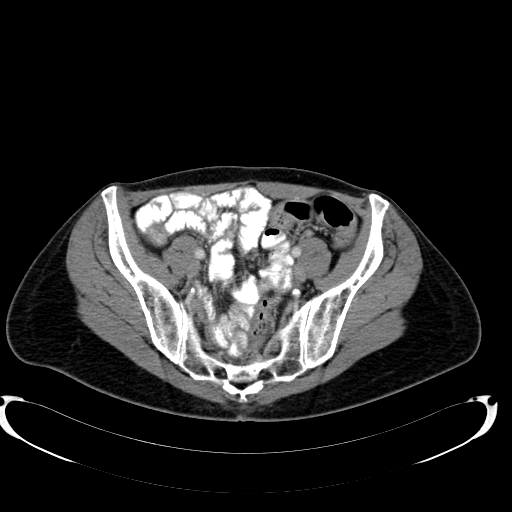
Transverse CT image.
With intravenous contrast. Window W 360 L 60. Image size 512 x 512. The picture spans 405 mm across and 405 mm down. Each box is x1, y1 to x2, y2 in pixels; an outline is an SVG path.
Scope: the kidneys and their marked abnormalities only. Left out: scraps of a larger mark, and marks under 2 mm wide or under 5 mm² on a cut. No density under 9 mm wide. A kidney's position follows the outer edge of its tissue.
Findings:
The slice lies below the level of the kidney, by about 10 cm; no kidney tissue is cut.